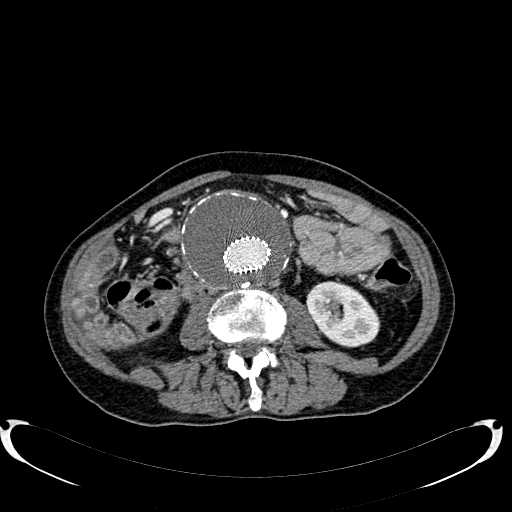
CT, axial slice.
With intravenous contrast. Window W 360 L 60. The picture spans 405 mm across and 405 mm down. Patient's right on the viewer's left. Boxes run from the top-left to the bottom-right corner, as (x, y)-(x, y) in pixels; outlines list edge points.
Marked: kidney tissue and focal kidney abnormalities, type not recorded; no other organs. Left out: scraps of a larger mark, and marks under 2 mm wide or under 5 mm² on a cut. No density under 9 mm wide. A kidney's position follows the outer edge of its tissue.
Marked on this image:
The right renal fossa holds no kidney. Left kidney tissue: (305, 280)-(383, 348), cut through its lower pole.